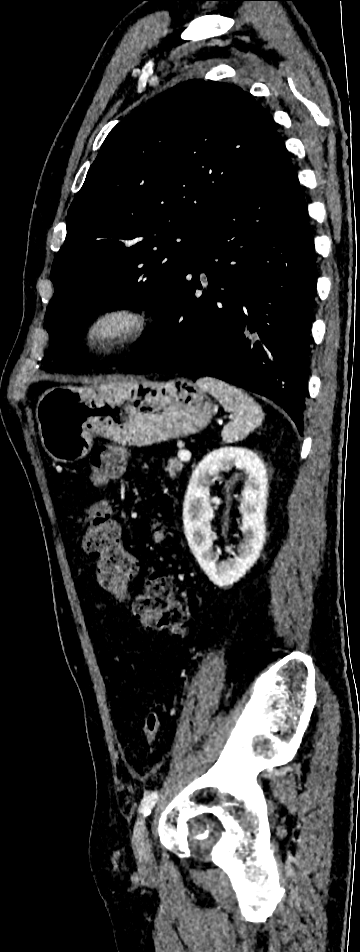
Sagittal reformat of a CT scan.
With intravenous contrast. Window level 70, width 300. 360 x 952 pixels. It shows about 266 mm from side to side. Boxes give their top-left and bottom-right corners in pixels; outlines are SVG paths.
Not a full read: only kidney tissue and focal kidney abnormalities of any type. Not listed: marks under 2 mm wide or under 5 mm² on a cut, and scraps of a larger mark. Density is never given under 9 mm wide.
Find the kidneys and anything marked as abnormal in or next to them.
Left kidney tissue: x1=180 y1=445 x2=270 y2=590.
No focal abnormality is marked in the left kidney on this image.